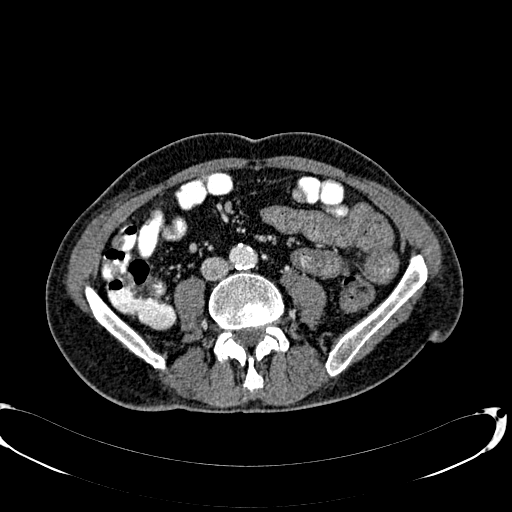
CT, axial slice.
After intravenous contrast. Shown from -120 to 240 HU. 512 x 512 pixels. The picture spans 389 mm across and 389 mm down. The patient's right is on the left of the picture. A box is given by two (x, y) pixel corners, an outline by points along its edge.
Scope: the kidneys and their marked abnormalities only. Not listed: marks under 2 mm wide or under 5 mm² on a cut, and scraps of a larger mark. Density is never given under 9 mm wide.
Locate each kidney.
The slice lies below the level of the kidney, by about 3 cm; no kidney tissue is cut.
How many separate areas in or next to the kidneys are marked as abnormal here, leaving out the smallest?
None.